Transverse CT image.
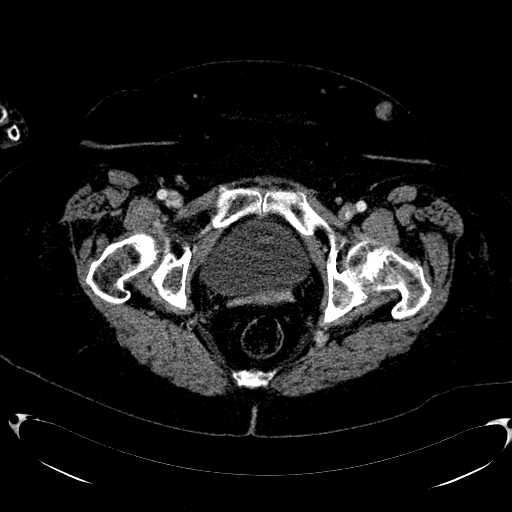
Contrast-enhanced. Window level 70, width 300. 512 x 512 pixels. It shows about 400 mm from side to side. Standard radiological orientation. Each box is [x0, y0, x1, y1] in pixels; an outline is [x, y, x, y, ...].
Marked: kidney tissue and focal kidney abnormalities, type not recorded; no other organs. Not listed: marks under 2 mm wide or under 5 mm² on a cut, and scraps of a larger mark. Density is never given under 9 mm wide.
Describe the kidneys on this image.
This slice is about 14 cm below the level of the kidneys and shows no kidney.